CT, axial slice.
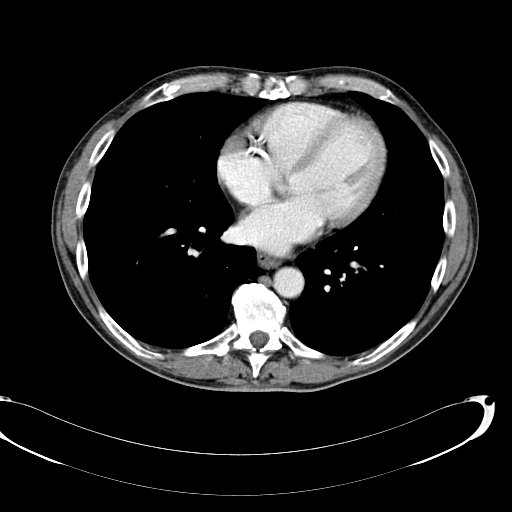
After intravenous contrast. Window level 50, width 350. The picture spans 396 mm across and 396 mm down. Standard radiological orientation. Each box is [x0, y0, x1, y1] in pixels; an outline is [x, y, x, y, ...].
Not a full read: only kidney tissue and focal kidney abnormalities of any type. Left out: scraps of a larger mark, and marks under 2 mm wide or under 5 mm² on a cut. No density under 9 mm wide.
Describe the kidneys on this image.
This slice is roughly 9 cm above the level of the kidney and shows no kidney.